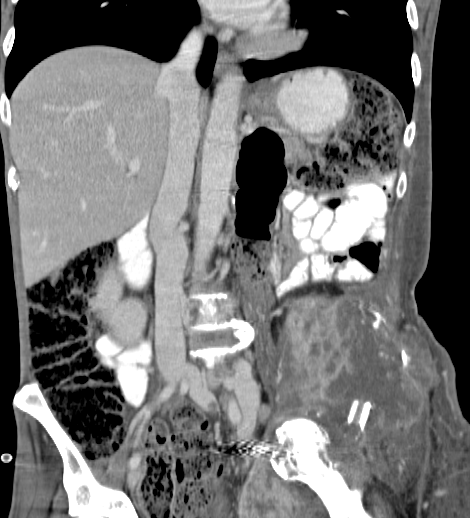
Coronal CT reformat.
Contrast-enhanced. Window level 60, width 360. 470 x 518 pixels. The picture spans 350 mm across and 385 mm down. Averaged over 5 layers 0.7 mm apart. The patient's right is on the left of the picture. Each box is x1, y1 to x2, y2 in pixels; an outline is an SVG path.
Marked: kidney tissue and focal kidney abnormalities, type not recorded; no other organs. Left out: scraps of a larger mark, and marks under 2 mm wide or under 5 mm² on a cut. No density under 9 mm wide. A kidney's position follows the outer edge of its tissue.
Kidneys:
Right kidney tissue: outline M112 268L123 282L124 286L122 289V296L127 301L136 299L144 306L147 322L143 331L139 335L137 342L133 344L123 343L99 315L98 304L96 302V294L104 276L107 271Z. The left kidney is not seen on this cut.
No focal abnormality is marked in the right kidney on this image.